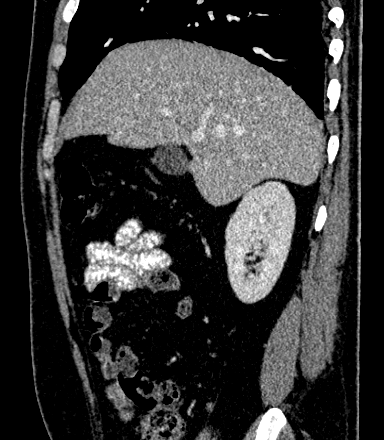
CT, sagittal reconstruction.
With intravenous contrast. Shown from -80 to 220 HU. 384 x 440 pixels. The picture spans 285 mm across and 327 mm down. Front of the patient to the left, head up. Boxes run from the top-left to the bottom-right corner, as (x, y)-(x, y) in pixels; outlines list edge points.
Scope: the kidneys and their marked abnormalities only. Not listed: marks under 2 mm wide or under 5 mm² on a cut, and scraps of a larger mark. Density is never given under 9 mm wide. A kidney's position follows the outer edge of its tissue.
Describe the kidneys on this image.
Right kidney tissue: outline (268, 182) (279, 183) (284, 186) (295, 200) (296, 218) (294, 231) (291, 236) (286, 261) (283, 265) (275, 285) (264, 298) (252, 304) (245, 304) (240, 301) (237, 297) (232, 289) (231, 282) (229, 280) (226, 258) (227, 228) (242, 199) (256, 187).
The right kidney shows no marked focal lesion here.